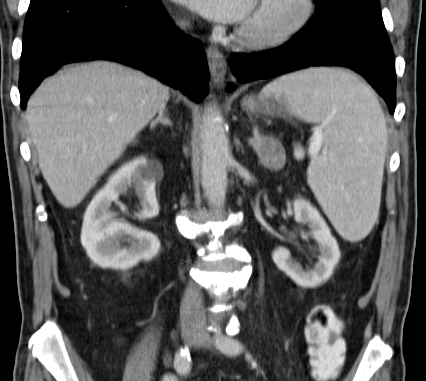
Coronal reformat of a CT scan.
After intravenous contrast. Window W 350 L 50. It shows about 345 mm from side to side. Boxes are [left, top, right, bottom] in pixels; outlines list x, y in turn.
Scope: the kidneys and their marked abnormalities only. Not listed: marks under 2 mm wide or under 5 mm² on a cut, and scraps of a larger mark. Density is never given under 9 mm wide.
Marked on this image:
Right kidney tissue: outline [136, 156, 144, 156, 149, 158, 147, 166, 140, 170, 140, 174, 142, 177, 144, 179, 155, 178, 157, 181, 160, 180, 157, 193, 160, 211, 155, 216, 148, 219, 142, 219, 136, 216, 135, 210, 139, 208, 138, 202, 135, 196, 136, 194, 133, 189, 128, 189, 112, 205, 112, 208, 114, 210, 114, 216, 112, 218, 115, 220, 127, 222, 140, 230, 148, 231, 157, 235, 160, 243, 160, 249, 151, 260, 144, 261, 126, 271, 101, 267, 94, 264, 85, 250, 81, 239, 81, 228, 86, 209, 95, 198, 97, 195, 96, 194, 107, 182, 112, 174, 121, 165]. Left kidney tissue: outline [298, 198, 303, 198, 309, 201, 318, 210, 330, 228, 330, 231, 335, 238, 340, 250, 340, 260, 330, 279, 320, 287, 314, 289, 304, 289, 299, 287, 293, 280, 277, 267, 272, 257, 273, 251, 278, 246, 284, 246, 289, 250, 293, 260, 304, 269, 312, 268, 317, 260, 319, 253, 313, 236, 307, 228, 300, 225, 294, 218, 293, 203].
| Finding | Site and notes | Size | Density | Location |
|---|---|---|---|---|
| focal abnormality, right kidney | medial upper pole | 19 by 19 mm | average density 15 HU, near water density | outline [149, 159, 155, 159, 159, 161, 162, 165, 163, 176, 158, 181, 155, 181, 154, 178, 143, 179, 140, 175, 140, 169, 147, 165] |
No focal abnormality is recorded in the left kidney on this cut.